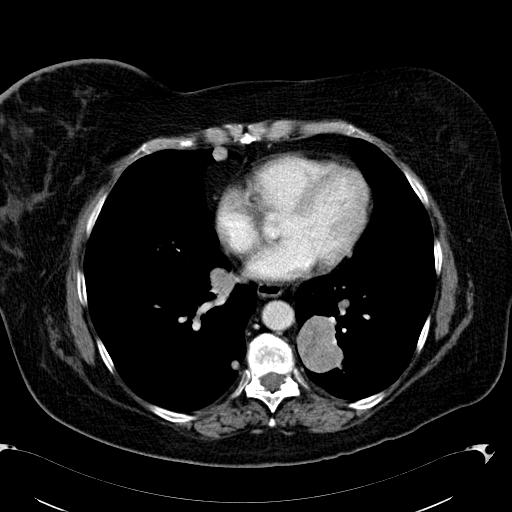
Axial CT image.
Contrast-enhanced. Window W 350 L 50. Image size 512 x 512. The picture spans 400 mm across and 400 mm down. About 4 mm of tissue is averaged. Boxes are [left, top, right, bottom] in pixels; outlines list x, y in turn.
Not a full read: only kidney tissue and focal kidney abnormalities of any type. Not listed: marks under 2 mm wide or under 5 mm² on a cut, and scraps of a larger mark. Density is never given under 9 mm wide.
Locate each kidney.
No kidney is on this slice, which lies about 8 cm above the level of the kidneys.
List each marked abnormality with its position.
None.